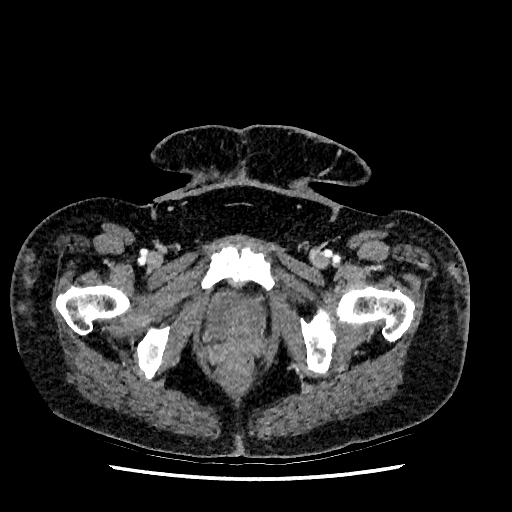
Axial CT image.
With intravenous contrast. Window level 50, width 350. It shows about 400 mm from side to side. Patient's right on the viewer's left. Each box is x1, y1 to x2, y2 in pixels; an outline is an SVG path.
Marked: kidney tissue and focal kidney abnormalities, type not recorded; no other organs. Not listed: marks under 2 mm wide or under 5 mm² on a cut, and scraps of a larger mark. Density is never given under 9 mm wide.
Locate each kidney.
This slice is about 16 cm below the level of the kidneys and shows no kidney.
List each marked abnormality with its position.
None.